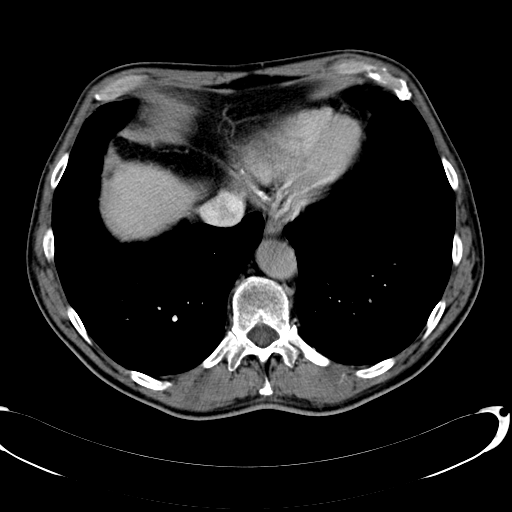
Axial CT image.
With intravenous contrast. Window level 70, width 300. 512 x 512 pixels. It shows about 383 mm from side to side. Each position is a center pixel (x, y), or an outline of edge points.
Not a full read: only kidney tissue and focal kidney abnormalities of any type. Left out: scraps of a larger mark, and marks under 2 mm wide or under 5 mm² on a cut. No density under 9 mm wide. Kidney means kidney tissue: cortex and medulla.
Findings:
This slice is roughly 6 cm above the level of the kidneys and shows no kidney.